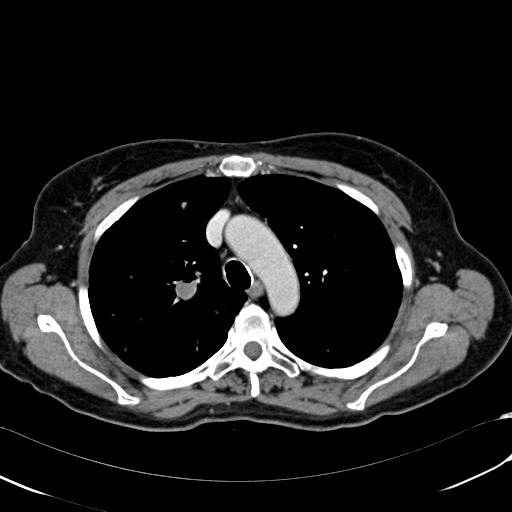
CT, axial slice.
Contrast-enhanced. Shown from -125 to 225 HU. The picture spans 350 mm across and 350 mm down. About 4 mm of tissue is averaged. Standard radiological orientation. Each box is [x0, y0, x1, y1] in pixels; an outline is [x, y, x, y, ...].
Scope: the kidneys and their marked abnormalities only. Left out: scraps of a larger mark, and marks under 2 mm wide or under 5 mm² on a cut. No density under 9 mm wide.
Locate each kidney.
No kidney is on this slice, which lies about 20 cm above the level of the kidneys.
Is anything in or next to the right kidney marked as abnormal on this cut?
No.
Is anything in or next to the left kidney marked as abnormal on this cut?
No.